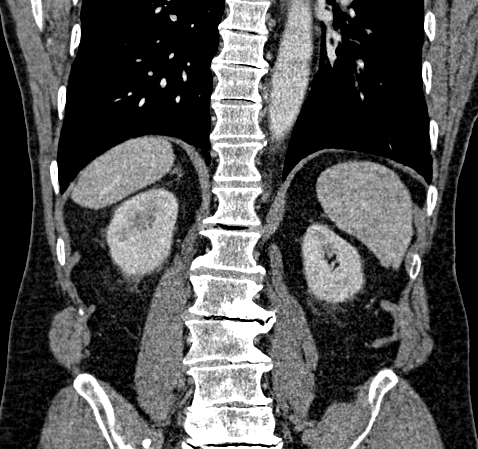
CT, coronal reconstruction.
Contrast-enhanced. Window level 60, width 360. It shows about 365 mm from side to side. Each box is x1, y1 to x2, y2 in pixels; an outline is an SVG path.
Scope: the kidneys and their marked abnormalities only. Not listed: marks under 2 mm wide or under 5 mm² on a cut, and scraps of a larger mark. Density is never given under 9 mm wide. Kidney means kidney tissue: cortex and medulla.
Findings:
Right kidney tissue: x1=105 y1=185 x2=181 y2=280. Left kidney tissue: x1=300 y1=221 x2=365 y2=304.
No abnormality is recorded in either kidney on this cut.